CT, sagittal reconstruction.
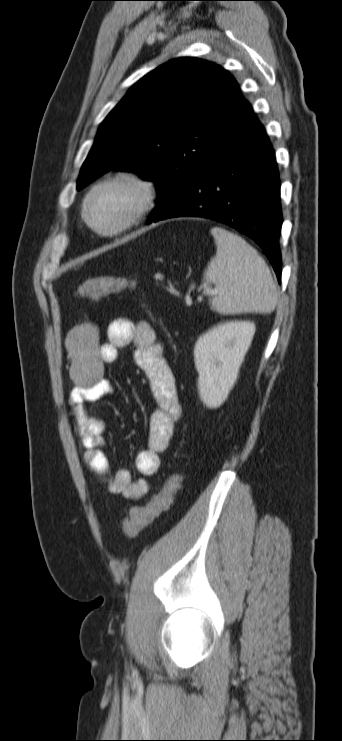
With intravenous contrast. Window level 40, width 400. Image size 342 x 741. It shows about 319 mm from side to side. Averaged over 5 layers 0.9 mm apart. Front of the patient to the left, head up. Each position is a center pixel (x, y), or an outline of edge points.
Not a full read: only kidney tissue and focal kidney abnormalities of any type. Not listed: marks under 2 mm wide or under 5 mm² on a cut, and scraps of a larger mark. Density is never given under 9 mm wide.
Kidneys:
Left kidney tissue: outline (232, 322) (248, 322) (255, 329) (232, 390) (222, 404) (213, 406) (208, 404) (201, 397) (199, 375) (194, 358) (195, 347) (201, 336) (206, 331).
No focal abnormality is marked in the left kidney on this image.